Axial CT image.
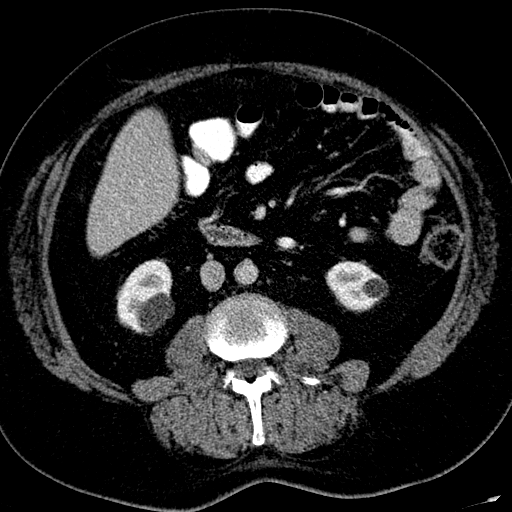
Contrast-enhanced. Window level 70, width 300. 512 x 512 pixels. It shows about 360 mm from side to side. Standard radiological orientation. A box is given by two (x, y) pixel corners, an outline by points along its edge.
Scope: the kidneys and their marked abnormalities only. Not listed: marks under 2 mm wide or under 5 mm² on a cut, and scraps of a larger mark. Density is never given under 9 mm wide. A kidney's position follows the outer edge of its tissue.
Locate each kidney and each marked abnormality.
Right kidney tissue: outline (154, 260) (160, 261) (166, 265) (171, 275) (171, 289) (168, 295) (163, 293) (159, 293) (138, 306) (138, 321) (140, 326) (146, 334) (141, 335) (131, 330) (122, 322) (117, 314) (117, 302) (120, 291) (128, 277) (139, 266), cut through its lower third. Left kidney tissue: outline (342, 261) (361, 262) (368, 266) (374, 273) (380, 277) (370, 279) (363, 286) (362, 289) (369, 297) (376, 297) (381, 299) (368, 310) (349, 310) (340, 304) (330, 289) (327, 282) (327, 274) (334, 266), at the level of its lower third.
The right kidney has a focal lesion of 31 x 24 mm, posteromedial part, outline (158, 293) (164, 293) (170, 296) (174, 301) (175, 312) (172, 317) (167, 319) (164, 324) (159, 328) (153, 332) (145, 333) (140, 327) (138, 322) (137, 307) (140, 303) (145, 302) (149, 298); mean about 10 HU, darker than the nearby kidney tissue (about 150 HU). Focal lesion of the left kidney, lateral part, 18 x 14 mm, outline (380, 277) (388, 283) (388, 291) (384, 296) (380, 298) (368, 297) (362, 290) (363, 285) (369, 279); attenuation near 5 HU, close to water in density, lower than the kidney tissue beside it (about 145 HU).
Summary: two marked focal lesions, the largest 31 x 24 mm on the right.